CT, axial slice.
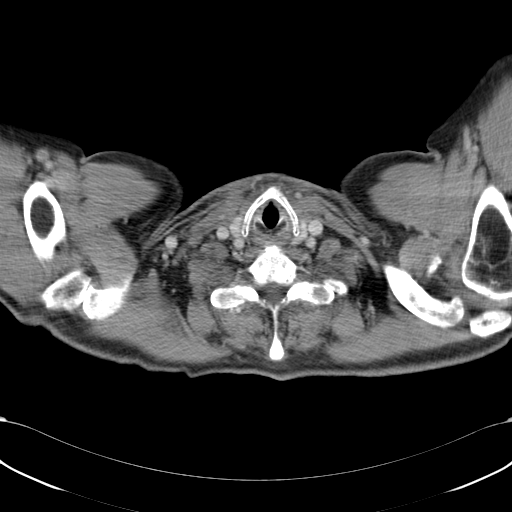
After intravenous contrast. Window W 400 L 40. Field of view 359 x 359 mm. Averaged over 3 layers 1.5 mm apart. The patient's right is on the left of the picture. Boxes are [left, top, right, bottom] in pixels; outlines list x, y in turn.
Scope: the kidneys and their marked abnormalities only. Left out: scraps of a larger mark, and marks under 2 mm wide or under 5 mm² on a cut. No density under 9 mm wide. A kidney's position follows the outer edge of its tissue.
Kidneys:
This slice is roughly 30 cm above the level of the kidneys and shows no kidney.